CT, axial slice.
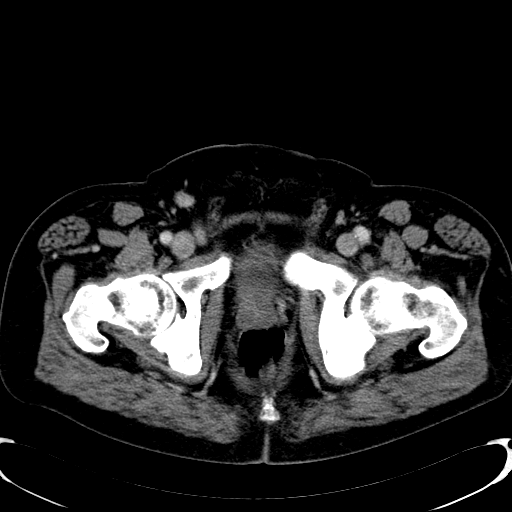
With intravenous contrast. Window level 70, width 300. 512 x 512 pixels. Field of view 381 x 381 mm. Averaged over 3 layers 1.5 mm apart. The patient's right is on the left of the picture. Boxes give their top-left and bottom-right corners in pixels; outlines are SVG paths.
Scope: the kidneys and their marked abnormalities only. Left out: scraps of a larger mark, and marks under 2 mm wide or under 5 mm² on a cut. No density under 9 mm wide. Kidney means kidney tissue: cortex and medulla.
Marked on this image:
No kidney is on this slice, which lies about 19 cm below the level of the kidneys.